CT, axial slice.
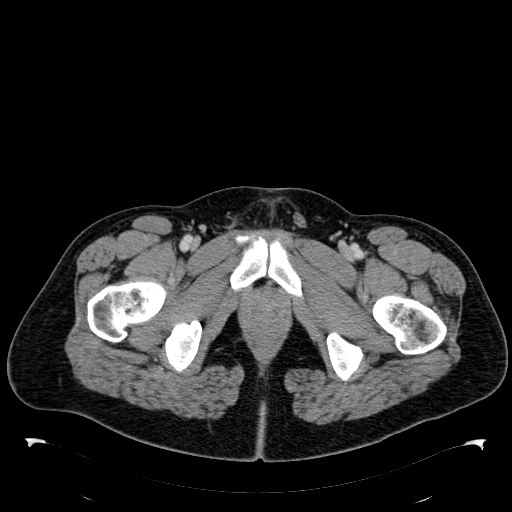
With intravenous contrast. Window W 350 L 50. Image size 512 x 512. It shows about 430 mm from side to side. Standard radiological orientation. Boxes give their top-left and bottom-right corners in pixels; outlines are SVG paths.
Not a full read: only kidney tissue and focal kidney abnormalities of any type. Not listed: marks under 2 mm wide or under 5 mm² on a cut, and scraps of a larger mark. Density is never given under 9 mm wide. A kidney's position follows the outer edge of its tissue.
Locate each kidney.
This slice is roughly 24 cm below the level of the kidneys and shows no kidney.
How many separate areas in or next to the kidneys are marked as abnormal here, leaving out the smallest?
None.